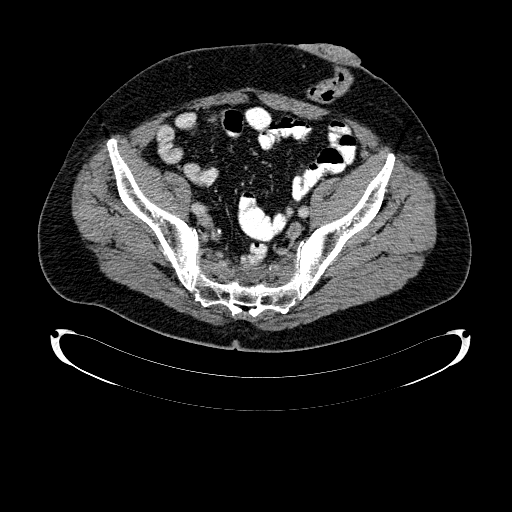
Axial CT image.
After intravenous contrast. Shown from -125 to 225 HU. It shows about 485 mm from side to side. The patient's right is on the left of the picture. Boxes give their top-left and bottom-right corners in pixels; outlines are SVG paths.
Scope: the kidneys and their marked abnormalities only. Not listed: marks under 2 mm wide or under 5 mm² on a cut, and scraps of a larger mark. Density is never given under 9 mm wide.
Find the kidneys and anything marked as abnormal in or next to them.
The slice lies below the level of the kidneys, by roughly 9 cm; no kidney tissue is cut.